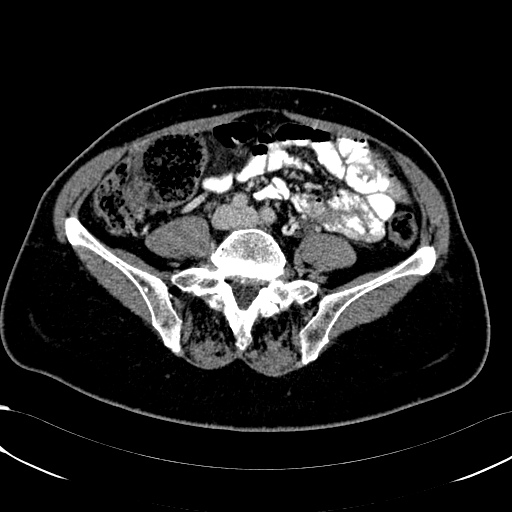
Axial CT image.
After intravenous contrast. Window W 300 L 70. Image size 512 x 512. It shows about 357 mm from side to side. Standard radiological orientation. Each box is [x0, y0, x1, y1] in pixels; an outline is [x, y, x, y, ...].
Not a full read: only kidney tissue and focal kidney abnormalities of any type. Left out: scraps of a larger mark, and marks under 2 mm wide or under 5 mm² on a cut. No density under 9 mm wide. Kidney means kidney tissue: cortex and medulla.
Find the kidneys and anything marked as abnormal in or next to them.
This slice is less than 3 cm below the level of the kidneys and shows no kidney.